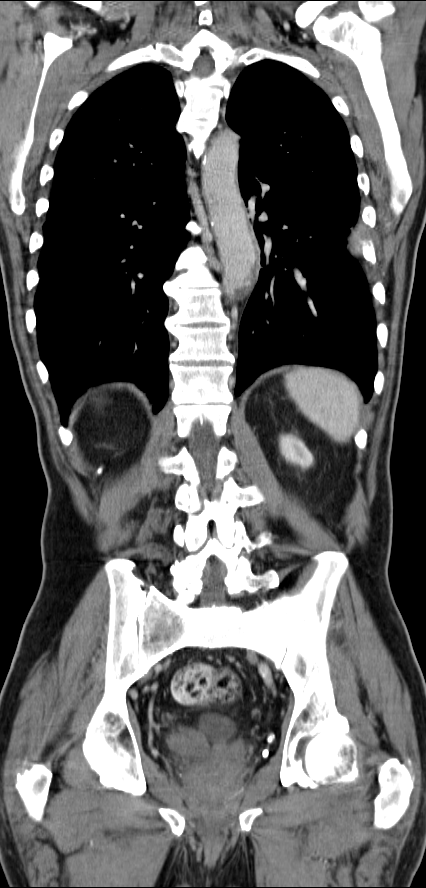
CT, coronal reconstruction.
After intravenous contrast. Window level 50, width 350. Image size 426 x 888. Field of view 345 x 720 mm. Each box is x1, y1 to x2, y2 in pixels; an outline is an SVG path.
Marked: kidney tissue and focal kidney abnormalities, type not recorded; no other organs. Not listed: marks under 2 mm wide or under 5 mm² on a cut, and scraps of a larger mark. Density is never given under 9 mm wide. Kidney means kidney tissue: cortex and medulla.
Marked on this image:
No right kidney on this image. The left renal parenchyma is at x1=277 y1=431 x2=316 y2=471.
No focal abnormality is marked in the left kidney on this image.